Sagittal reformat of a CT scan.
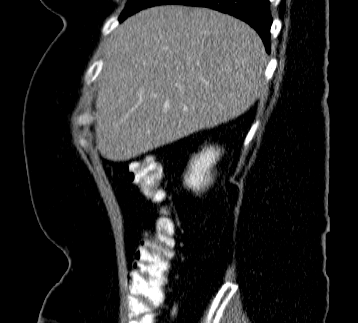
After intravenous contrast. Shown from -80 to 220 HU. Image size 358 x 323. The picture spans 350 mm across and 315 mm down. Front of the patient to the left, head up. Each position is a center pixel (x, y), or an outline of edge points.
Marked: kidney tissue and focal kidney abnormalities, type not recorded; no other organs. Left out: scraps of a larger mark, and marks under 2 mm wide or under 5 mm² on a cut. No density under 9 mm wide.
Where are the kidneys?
Right kidney tissue: outline (209, 147) (218, 150) (218, 156) (210, 168) (210, 181) (202, 189) (198, 190) (192, 189) (188, 187) (187, 185) (188, 178) (187, 177) (190, 171) (190, 164) (199, 153).
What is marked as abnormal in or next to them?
No lesion is recorded in the right kidney on this cut.